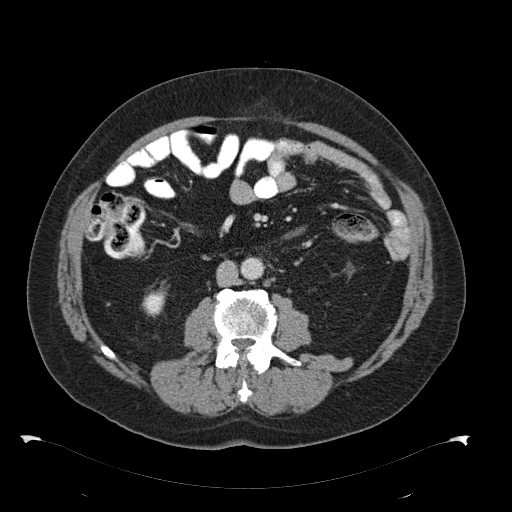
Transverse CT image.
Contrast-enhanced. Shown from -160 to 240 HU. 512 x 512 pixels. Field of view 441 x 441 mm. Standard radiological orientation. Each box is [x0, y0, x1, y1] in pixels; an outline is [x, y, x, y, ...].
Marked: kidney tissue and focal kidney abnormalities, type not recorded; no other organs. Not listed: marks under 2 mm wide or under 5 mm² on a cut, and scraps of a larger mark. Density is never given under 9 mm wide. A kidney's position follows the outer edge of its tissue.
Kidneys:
The right renal parenchyma is at [142, 289, 167, 317]; the slice crosses its lower third. No left kidney on this image.
No lesion is recorded in the right kidney on this cut.